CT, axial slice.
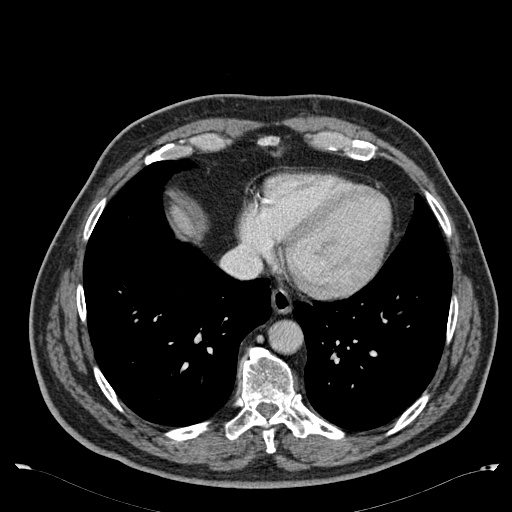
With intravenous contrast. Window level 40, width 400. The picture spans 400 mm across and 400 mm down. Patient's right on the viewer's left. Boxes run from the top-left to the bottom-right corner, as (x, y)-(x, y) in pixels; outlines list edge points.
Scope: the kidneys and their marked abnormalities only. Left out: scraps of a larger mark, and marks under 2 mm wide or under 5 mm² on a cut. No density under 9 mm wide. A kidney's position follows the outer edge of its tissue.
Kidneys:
This slice is roughly 7 cm above the level of the kidneys and shows no kidney.